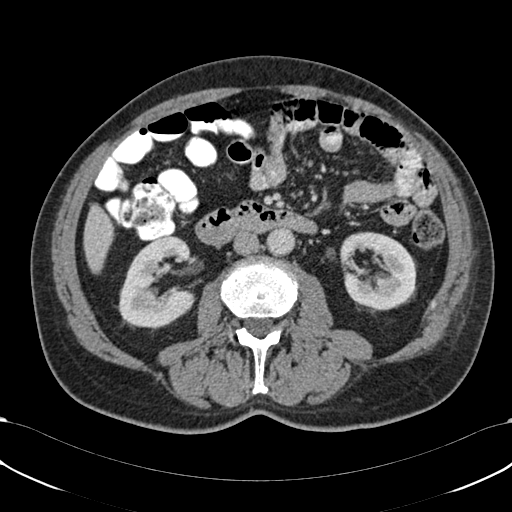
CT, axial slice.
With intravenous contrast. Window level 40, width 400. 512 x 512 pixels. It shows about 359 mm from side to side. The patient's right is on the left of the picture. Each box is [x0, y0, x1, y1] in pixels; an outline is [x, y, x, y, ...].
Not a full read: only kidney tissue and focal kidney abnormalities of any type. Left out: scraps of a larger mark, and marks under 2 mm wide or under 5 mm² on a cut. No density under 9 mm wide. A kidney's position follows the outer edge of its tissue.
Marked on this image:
Right kidney tissue: outline [165, 238, 178, 238, 179, 240, 183, 241, 187, 245, 188, 250, 190, 251, 190, 257, 187, 260, 183, 261, 177, 261, 176, 257, 165, 258, 160, 263, 160, 272, 157, 275, 157, 280, 150, 286, 150, 289, 157, 295, 158, 298, 163, 297, 165, 294, 172, 291, 174, 288, 179, 291, 191, 291, 194, 292, 195, 302, 193, 307, 189, 309, 184, 315, 176, 319, 175, 321, 171, 322, 170, 324, 166, 325, 165, 327, 138, 327, 137, 325, 131, 324, 130, 322, 126, 321, 121, 315, 121, 291, 123, 290, 124, 284, 126, 283, 128, 270, 130, 269, 135, 257, 148, 245, 152, 244, 155, 241, 164, 240], cut through its interpolar region. Left kidney tissue: outline [361, 232, 374, 232, 375, 234, 382, 234, 392, 238, 393, 240, 399, 242, 408, 251, 412, 259, 414, 260, 416, 272, 415, 292, 414, 295, 404, 304, 391, 309, 374, 309, 358, 304, 349, 295, 347, 291, 347, 286, 345, 285, 345, 274, 348, 272, 349, 274, 357, 277, 360, 281, 369, 282, 373, 285, 375, 284, 377, 278, 387, 277, 389, 275, 384, 268, 384, 263, 382, 262, 381, 256, 368, 250, 356, 251, 354, 255, 342, 264, 342, 244, 351, 235, 360, 234], at the level of its interpolar region.
The left kidney shows no marked focal lesion here.